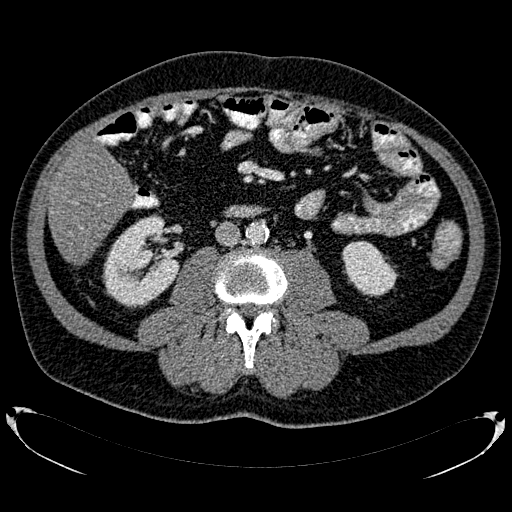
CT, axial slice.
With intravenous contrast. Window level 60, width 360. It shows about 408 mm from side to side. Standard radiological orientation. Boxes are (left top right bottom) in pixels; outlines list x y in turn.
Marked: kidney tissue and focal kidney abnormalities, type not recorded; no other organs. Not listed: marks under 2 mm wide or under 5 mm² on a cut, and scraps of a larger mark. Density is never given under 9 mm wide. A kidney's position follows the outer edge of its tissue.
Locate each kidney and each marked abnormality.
Right kidney tissue: outline (155 216 163 220 162 235 159 238 156 236 149 237 144 242 143 245 145 250 152 251 151 260 148 262 147 265 140 267 139 269 130 269 128 271 128 273 134 279 141 281 158 264 159 261 164 257 169 257 170 259 178 262 177 275 174 278 172 284 162 292 156 299 150 301 148 304 143 306 127 306 115 299 110 294 107 285 105 284 105 267 107 266 108 257 115 242 125 231 135 225 137 222 143 220 144 218); the slice crosses its interpolar region. Left kidney tissue: outline (358 241 371 243 379 251 380 255 392 267 395 272 397 281 395 282 395 286 393 289 389 291 387 294 381 296 365 295 356 289 353 283 349 280 348 276 346 275 345 263 343 260 344 248 349 243), at the level of its lower pole.
No abnormality is recorded in either kidney on this cut.